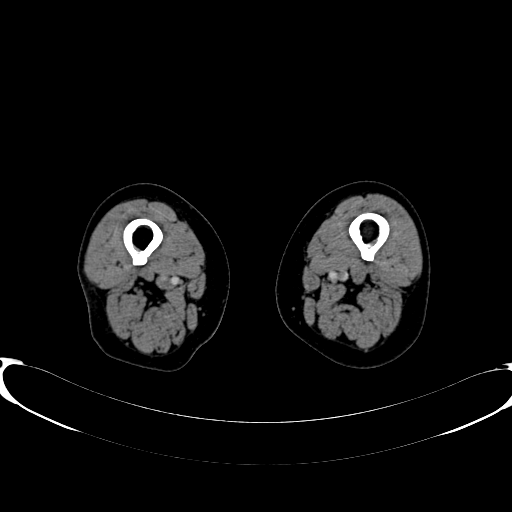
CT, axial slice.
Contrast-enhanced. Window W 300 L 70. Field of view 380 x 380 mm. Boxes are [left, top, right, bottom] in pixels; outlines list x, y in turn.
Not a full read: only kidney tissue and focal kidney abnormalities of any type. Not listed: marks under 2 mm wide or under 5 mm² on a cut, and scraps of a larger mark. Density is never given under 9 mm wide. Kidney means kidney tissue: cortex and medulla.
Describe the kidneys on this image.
The slice lies below the level of the kidneys, by about 41 cm; no kidney tissue is cut.